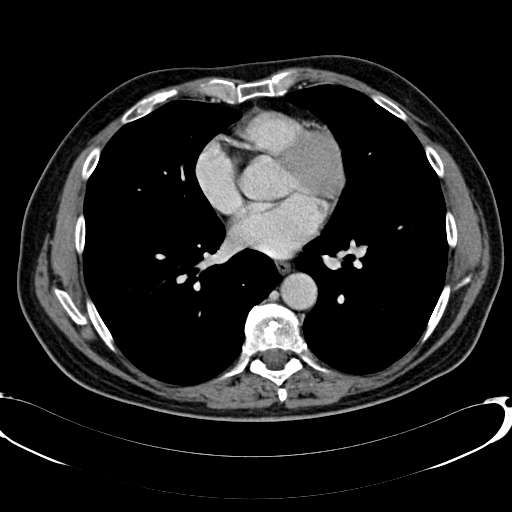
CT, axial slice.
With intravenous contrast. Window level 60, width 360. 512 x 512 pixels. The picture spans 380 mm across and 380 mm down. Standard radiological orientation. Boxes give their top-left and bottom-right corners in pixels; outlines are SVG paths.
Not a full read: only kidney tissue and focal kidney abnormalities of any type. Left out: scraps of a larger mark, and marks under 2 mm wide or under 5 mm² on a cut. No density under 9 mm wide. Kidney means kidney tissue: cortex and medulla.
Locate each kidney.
The slice lies above the level of the kidneys, by roughly 9 cm; no kidney tissue is cut.
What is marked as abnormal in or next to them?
None.